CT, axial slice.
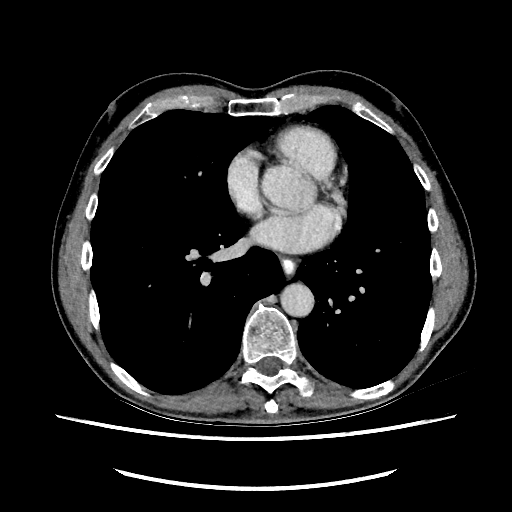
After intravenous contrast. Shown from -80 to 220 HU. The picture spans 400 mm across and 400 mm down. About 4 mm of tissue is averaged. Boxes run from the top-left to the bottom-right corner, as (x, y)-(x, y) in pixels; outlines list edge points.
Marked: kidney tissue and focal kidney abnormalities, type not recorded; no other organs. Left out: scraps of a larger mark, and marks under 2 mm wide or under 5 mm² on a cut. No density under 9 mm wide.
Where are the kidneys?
This slice is about 9 cm above the level of the kidneys and shows no kidney.
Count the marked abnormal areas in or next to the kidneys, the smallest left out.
None.